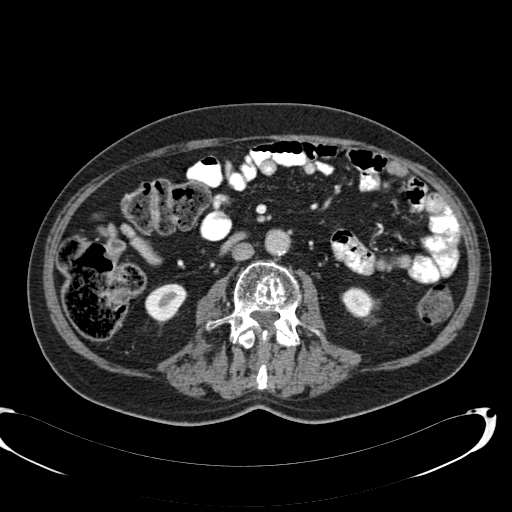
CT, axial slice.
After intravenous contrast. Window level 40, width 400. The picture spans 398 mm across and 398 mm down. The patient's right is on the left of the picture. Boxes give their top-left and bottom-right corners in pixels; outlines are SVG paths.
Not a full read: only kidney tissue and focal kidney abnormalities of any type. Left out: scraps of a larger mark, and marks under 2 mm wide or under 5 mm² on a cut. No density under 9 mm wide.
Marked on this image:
Right kidney tissue: outline M167 284H179L186 290V296L177 312L171 318L158 321L149 316L145 308V301L155 289L160 288Z, cut through its lower third. Left kidney tissue: outline M350 289L361 290L366 292L371 297L373 306L371 309V312L367 316L357 317L352 314L345 306L343 297L344 294Z, at the level of its lower third.
No focal abnormality is marked in either kidney on this image.